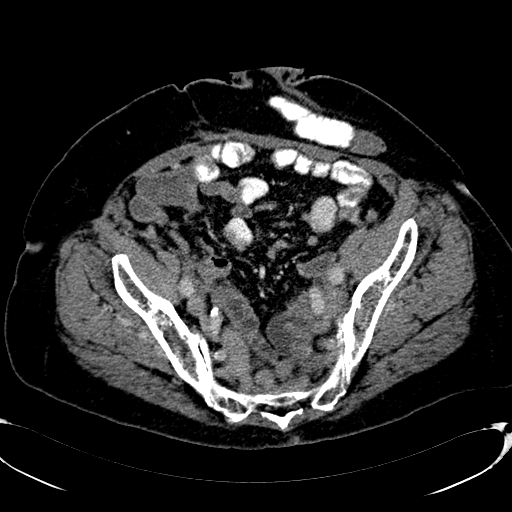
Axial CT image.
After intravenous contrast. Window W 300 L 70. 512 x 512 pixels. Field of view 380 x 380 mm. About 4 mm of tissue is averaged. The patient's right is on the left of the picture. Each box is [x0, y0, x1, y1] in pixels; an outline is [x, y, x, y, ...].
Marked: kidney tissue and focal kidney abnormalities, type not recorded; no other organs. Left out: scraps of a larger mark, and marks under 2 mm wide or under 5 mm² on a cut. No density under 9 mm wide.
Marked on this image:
The slice lies below the level of the kidneys, by about 6 cm; no kidney tissue is cut.